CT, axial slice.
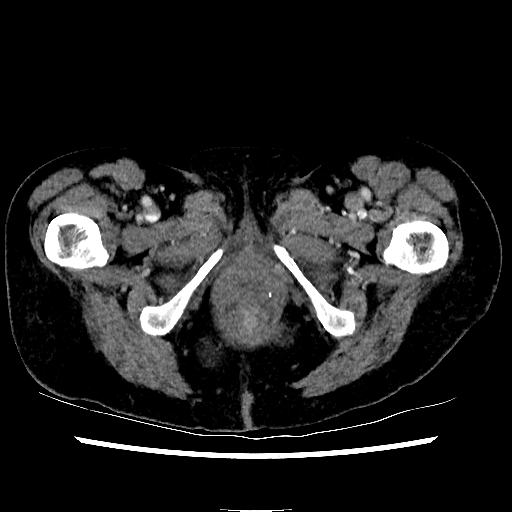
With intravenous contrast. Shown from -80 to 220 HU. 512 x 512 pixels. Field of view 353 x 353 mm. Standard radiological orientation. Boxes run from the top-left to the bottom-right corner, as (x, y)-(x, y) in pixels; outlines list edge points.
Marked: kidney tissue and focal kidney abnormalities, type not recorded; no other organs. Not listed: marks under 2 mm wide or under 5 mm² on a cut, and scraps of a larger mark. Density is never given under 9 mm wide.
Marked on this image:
The slice lies below the level of the kidneys, by roughly 20 cm; no kidney tissue is cut.